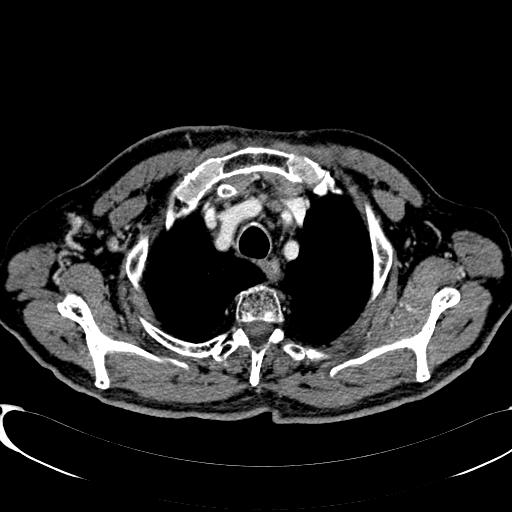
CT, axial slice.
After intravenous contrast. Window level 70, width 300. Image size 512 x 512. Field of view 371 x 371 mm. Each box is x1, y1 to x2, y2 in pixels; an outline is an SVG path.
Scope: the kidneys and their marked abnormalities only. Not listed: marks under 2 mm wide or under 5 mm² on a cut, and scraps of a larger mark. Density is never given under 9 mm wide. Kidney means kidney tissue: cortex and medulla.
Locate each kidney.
The slice lies above the level of the kidneys, by roughly 21 cm; no kidney tissue is cut.
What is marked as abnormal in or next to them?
None.